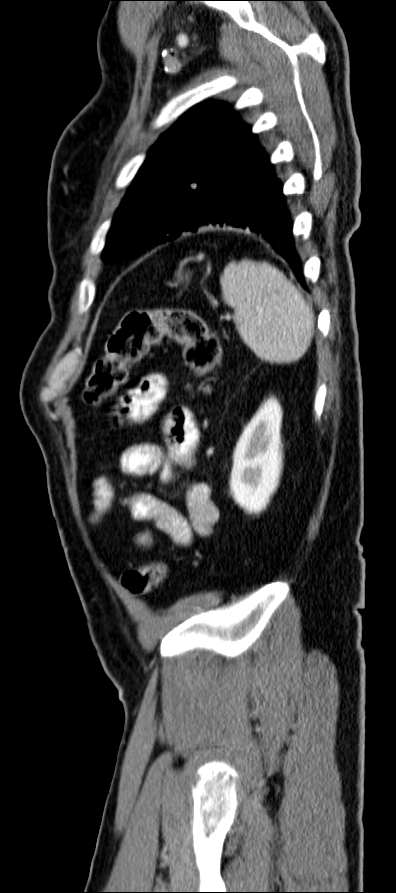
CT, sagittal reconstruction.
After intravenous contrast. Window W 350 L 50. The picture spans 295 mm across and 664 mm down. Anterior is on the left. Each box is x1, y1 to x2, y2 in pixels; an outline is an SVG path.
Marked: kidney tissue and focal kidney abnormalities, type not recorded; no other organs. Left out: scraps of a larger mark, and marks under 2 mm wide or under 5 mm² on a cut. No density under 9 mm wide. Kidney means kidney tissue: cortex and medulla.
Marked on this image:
Left kidney x1=227 y1=396 x2=285 y2=517.
No focal abnormality is recorded in the left kidney on this cut.